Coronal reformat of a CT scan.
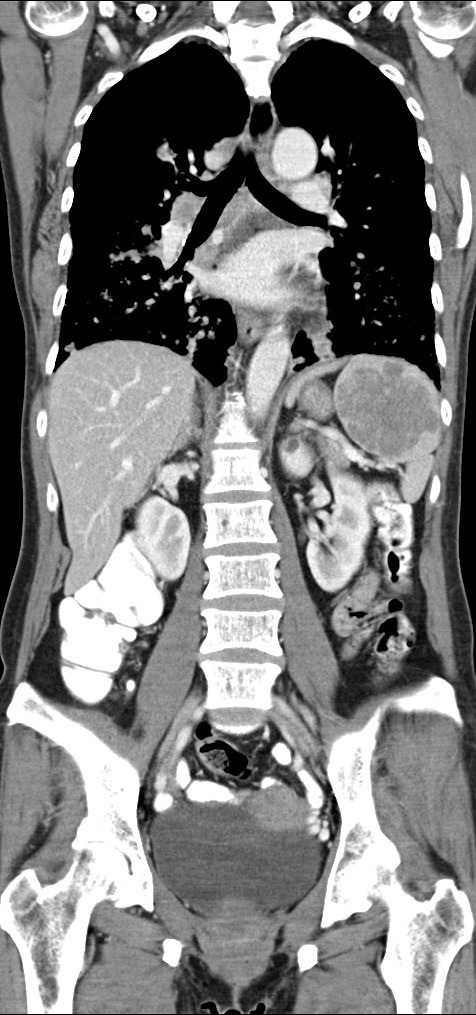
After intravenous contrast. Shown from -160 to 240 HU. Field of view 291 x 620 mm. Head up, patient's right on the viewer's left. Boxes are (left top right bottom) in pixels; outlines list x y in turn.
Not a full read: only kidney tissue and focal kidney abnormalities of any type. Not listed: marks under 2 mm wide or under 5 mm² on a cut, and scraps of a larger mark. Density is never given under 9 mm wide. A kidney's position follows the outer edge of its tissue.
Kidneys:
Right kidney tissue: (135 495 192 584). Left kidney tissue: in two parts, outline (300 440 304 441 311 450 312 467 308 473 302 476 294 476 286 472 283 467 280 457 280 446 282 442 286 441 286 445 283 449 284 450 286 452 293 453 299 447) and outline (330 467 338 467 347 474 352 475 362 481 371 498 371 506 369 511 372 519 371 530 364 548 364 555 359 568 342 588 334 592 326 591 319 585 313 576 311 568 307 561 307 546 310 540 318 540 321 546 325 550 327 550 321 535 325 529 325 526 329 524 333 519 335 495 330 480).
[{"finding": "focal lesion", "kidney": "left", "site": "upper pole", "size": "9 x 8 mm", "location": "(284 440 301 454)"}]
No focal lesion is recorded in the right kidney on this cut.